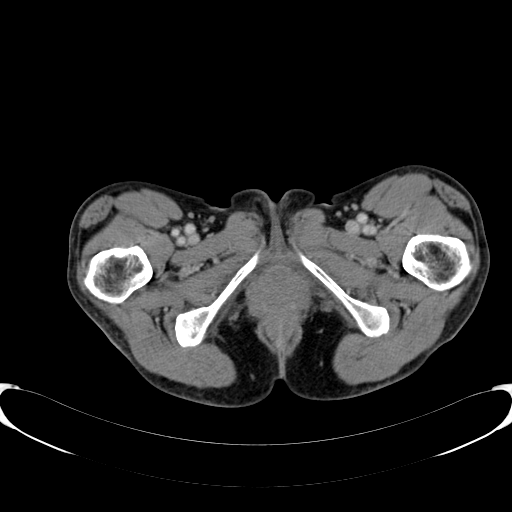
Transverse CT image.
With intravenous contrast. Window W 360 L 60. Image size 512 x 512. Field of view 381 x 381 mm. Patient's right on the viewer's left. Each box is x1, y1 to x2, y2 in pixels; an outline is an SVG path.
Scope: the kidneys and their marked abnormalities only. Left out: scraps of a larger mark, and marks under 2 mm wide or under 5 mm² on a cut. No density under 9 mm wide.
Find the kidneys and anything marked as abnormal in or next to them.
This slice is about 18 cm below the level of the kidneys and shows no kidney.